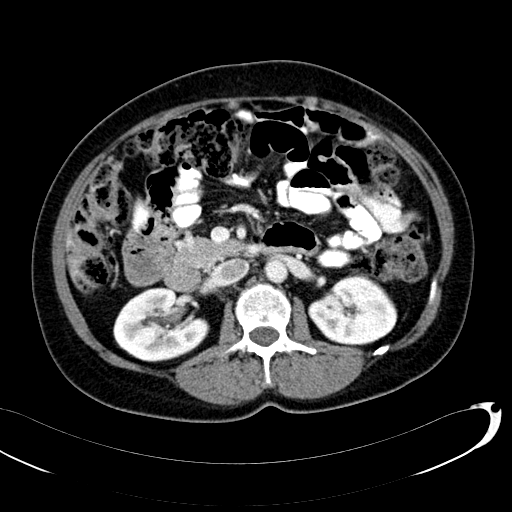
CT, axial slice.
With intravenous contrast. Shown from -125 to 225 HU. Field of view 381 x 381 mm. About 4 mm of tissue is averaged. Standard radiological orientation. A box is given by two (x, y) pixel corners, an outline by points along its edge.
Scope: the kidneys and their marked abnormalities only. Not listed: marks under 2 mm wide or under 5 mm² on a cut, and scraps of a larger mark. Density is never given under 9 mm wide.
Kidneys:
Right kidney tissue: (111, 286)-(210, 363), at the level of its middle third. The left renal parenchyma is at (307, 275)-(399, 346), at the level of its middle third.
No focal abnormality is marked in either kidney on this image.